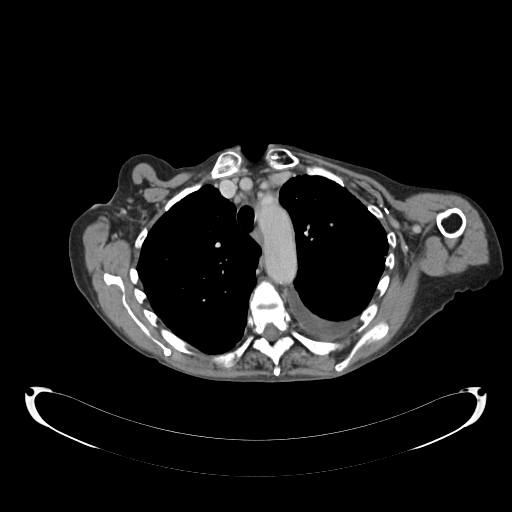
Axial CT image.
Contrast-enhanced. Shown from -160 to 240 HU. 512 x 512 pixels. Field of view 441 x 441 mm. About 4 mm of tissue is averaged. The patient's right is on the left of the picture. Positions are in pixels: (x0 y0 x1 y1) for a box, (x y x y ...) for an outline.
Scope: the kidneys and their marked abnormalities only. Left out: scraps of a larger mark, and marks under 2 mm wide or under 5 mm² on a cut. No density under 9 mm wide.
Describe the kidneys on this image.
The slice lies above the level of the kidneys, by roughly 16 cm; no kidney tissue is cut.